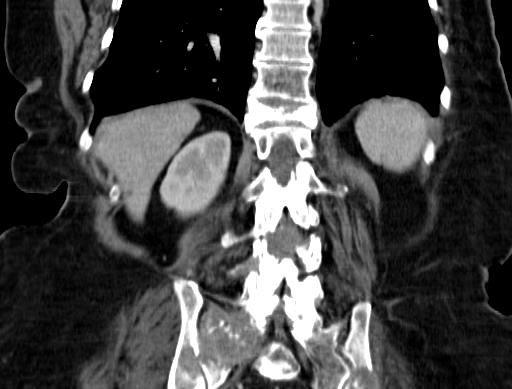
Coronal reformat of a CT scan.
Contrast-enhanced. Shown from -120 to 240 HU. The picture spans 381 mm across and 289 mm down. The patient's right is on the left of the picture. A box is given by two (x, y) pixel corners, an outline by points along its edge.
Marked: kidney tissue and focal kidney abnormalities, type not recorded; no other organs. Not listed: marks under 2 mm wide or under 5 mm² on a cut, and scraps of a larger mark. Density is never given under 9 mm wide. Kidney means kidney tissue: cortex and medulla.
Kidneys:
Right kidney tissue: (158, 129)-(233, 220). The left kidney is not seen on this cut.
The right kidney shows no marked lesion here.